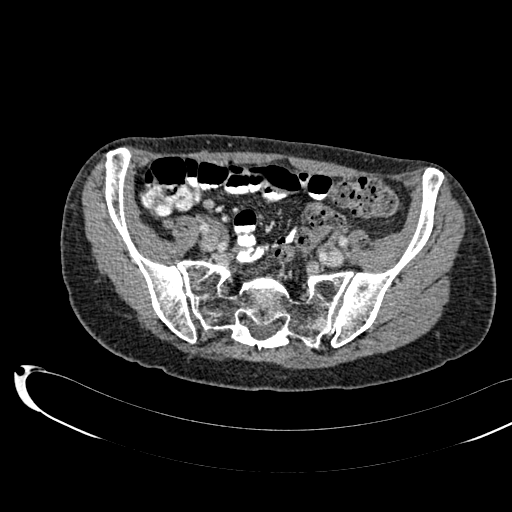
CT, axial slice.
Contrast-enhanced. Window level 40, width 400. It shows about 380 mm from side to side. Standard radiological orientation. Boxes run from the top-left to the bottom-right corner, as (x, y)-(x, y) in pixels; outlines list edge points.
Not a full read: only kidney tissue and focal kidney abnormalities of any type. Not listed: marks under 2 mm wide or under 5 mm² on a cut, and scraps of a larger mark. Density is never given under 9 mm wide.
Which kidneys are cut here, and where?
The slice lies below the level of the kidneys, by roughly 11 cm; no kidney tissue is cut.
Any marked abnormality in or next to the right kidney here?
No.
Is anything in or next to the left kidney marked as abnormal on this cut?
No.